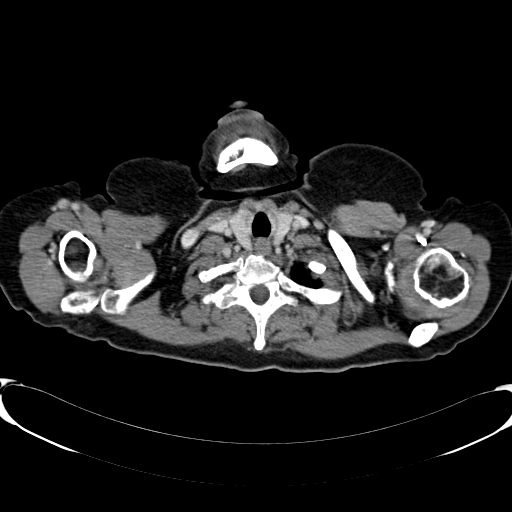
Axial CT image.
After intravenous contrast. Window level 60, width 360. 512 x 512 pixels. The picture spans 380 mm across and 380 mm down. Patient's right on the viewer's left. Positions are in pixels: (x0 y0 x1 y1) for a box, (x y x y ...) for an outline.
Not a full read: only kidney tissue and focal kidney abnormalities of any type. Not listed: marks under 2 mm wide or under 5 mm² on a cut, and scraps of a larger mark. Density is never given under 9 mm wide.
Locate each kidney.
This slice is about 20 cm above the level of the kidneys and shows no kidney.
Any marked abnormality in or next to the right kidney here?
No.
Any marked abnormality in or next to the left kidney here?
No.